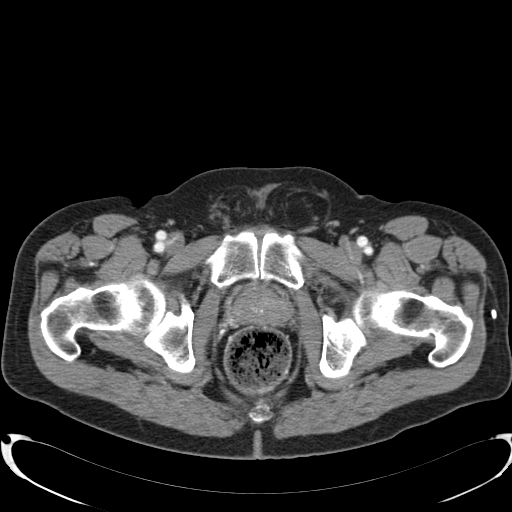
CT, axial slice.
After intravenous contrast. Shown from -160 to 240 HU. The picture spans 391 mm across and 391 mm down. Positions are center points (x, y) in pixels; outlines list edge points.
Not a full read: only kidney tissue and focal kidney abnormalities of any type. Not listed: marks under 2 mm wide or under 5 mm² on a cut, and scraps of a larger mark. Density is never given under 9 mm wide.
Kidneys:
No kidney is on this slice, which lies roughly 18 cm below the level of the kidney.